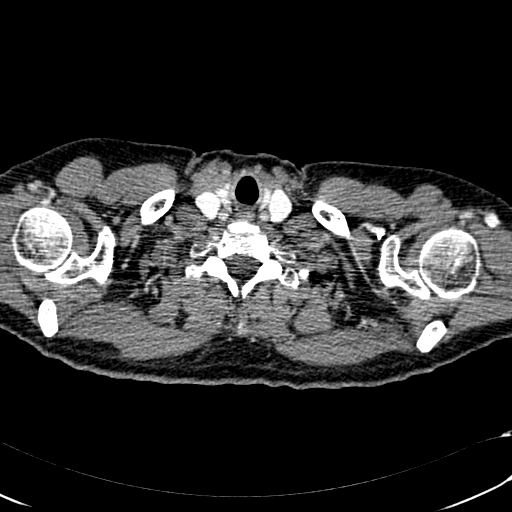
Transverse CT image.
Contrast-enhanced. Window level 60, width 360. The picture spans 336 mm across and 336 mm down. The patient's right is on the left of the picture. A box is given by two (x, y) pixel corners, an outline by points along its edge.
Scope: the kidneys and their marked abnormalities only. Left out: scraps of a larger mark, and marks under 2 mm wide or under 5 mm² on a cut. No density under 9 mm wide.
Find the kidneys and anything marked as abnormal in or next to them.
The slice lies above the level of the kidneys, by about 27 cm; no kidney tissue is cut.